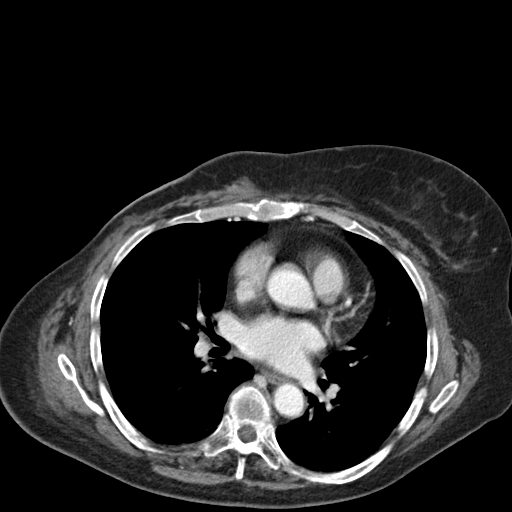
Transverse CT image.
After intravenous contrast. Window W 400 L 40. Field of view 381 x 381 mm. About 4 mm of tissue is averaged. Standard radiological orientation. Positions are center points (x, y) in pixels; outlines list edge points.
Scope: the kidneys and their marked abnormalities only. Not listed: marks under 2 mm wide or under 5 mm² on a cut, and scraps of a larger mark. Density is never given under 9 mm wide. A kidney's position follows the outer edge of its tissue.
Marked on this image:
No kidney is on this slice, which lies about 10 cm above the level of the kidneys.